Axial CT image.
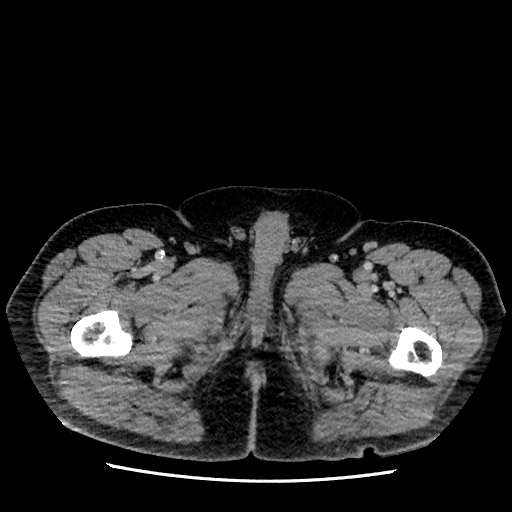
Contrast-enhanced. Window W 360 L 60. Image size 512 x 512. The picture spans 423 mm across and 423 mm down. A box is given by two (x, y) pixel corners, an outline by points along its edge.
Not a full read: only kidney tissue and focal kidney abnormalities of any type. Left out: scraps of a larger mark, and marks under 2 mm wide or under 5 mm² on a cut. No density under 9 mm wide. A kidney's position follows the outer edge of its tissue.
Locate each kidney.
This slice is roughly 21 cm below the level of the kidneys and shows no kidney.
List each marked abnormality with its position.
None.